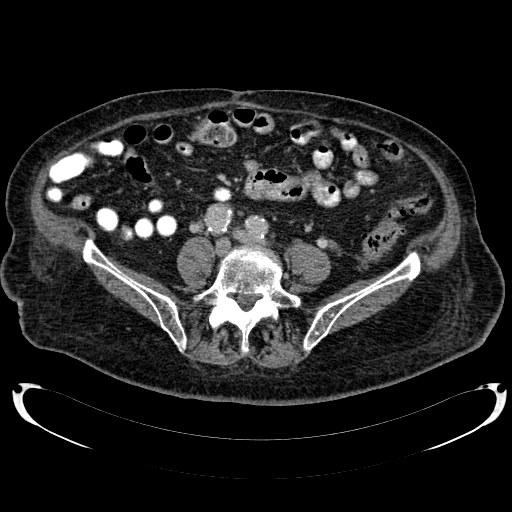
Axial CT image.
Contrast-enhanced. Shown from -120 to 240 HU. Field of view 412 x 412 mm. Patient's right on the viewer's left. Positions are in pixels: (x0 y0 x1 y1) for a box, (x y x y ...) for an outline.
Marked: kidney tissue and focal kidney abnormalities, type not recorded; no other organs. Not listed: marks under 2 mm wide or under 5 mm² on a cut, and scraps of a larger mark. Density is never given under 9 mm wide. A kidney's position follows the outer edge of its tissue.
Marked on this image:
The slice lies below the level of the kidneys, by roughly 3 cm; no kidney tissue is cut.